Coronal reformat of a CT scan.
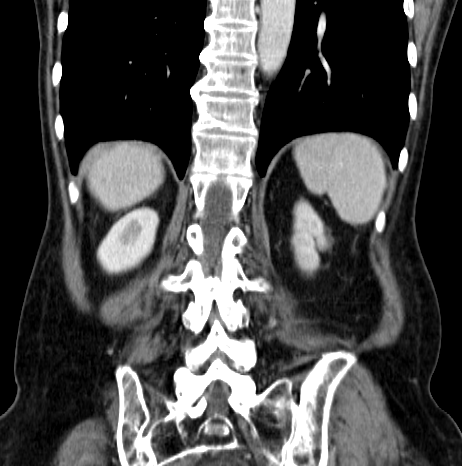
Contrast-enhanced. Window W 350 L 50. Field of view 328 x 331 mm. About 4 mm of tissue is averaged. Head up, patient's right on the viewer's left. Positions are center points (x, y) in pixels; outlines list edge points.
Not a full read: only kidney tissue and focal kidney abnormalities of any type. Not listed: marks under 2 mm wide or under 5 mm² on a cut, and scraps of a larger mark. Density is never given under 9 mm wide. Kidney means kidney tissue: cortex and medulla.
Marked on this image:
Right kidney tissue: outline (143, 208) (149, 208) (156, 212) (158, 214) (159, 220) (150, 253) (145, 259) (132, 268) (128, 268) (120, 272) (108, 272) (108, 270) (100, 262) (97, 254) (102, 244) (102, 241) (108, 231) (116, 224) (117, 221) (129, 213). Left kidney tissue: outline (299, 201) (306, 201) (323, 222) (325, 225) (326, 238) (330, 242) (330, 248) (326, 249) (324, 247) (323, 249) (319, 250) (318, 255) (320, 261) (317, 265) (315, 272) (312, 274) (306, 274) (295, 258) (296, 251) (293, 245) (293, 234) (296, 231) (296, 228) (294, 225) (294, 216) (295, 208).
No focal abnormality is marked in either kidney on this image.